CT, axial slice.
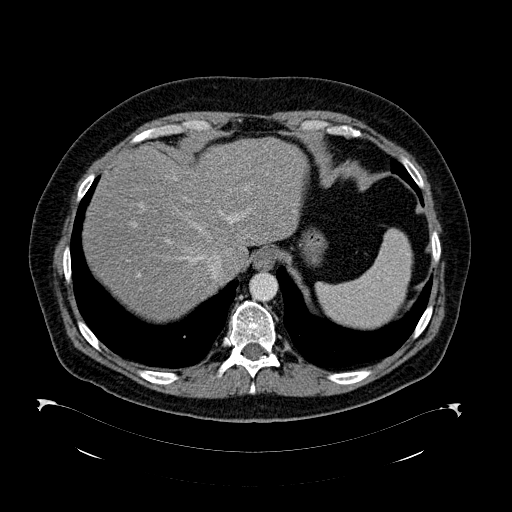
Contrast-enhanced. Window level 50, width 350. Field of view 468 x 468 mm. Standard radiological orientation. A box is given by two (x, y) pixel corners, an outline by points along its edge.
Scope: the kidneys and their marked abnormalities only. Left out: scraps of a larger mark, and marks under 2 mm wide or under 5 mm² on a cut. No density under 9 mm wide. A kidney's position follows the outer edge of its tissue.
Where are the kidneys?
This slice is roughly 5 cm above the level of the kidneys and shows no kidney.
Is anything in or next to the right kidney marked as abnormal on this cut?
No.
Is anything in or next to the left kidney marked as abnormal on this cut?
No.